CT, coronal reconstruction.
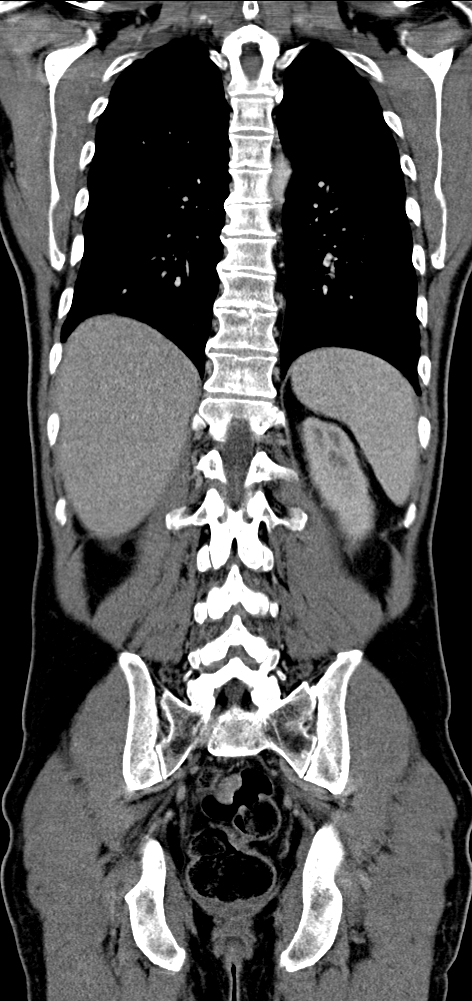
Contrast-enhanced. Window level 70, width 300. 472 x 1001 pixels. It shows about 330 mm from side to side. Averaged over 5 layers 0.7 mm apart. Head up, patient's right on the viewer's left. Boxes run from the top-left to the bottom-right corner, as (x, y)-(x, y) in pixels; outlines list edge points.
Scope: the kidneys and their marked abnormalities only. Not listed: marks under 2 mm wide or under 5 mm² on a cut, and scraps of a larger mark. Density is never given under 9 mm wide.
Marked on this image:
No right kidney on this image. The left renal parenchyma is at (300, 415)-(377, 543).
No abnormality is recorded in the left kidney on this cut.